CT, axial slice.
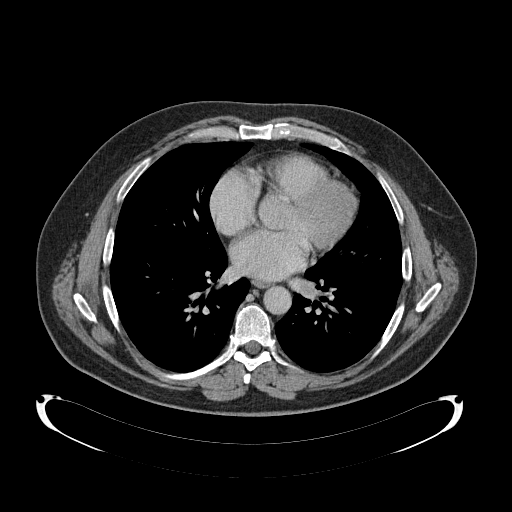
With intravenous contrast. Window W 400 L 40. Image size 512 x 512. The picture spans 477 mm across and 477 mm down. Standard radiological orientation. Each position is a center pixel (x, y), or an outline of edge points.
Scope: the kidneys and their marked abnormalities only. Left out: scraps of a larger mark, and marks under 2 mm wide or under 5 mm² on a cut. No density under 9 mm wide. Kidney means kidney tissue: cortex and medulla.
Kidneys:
The slice lies above the level of the kidneys, by roughly 12 cm; no kidney tissue is cut.